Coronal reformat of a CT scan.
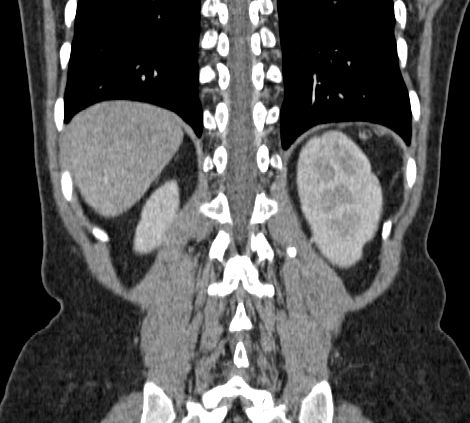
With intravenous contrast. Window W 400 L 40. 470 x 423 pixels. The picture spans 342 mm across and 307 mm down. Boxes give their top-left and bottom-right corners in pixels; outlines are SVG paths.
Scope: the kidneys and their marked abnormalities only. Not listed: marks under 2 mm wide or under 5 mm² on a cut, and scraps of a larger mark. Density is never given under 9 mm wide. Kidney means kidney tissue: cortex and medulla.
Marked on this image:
Right kidney x1=130 y1=178 x2=183 y2=258. The left renal parenchyma is at x1=295 y1=128 x2=384 y2=268.
No focal abnormality is marked in either kidney on this image.